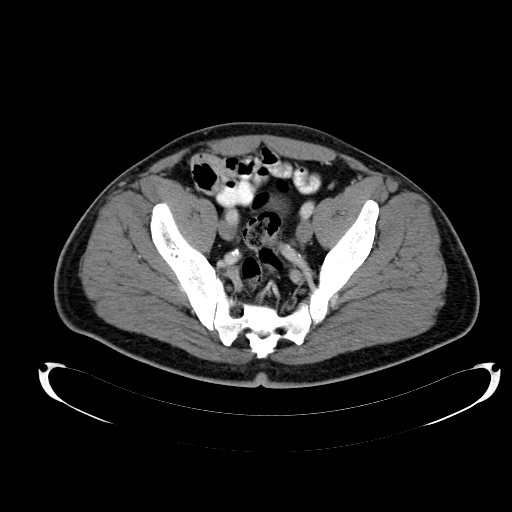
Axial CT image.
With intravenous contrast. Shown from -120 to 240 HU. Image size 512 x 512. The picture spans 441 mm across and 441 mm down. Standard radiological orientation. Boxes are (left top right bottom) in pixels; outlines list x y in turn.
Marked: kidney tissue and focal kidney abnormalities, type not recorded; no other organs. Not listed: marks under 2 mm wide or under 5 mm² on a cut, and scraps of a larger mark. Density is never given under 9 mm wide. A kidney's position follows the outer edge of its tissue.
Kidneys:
The slice lies below the level of the kidneys, by roughly 12 cm; no kidney tissue is cut.